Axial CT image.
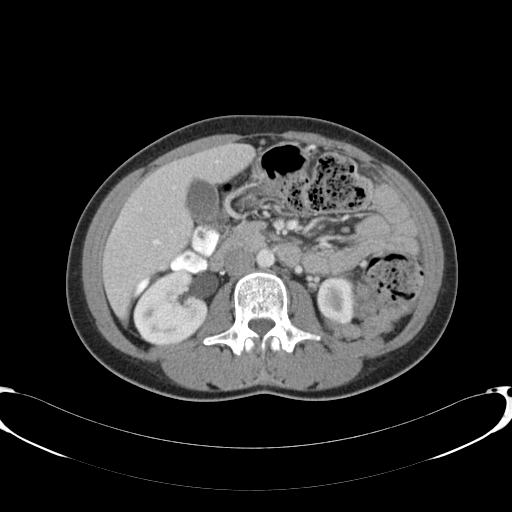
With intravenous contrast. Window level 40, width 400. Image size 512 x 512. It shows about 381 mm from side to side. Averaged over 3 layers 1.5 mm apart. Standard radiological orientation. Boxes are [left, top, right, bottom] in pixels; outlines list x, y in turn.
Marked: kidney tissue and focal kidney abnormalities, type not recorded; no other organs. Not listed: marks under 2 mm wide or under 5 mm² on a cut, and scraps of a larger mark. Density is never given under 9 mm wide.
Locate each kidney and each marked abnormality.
Right kidney [132, 270, 208, 347]; the slice crosses its mid portion. Left kidney [315, 276, 357, 328].
49 mm focal lesion of the left kidney, posterolateral part, outline [360, 288, 367, 289, 372, 293, 372, 303, 376, 307, 391, 313, 390, 330, 385, 333, 379, 334, 377, 340, 365, 340, 361, 336, 339, 337, 336, 332, 333, 329, 328, 328, 325, 323, 325, 319, 327, 318, 335, 320, 339, 326, 362, 327, 363, 326, 360, 325, 364, 321, 364, 320, 362, 318, 360, 319, 357, 312, 357, 292]; average density 60 HU, hypodense to the adjacent parenchyma (155 HU).
No focal abnormality is marked in the right kidney on this image.